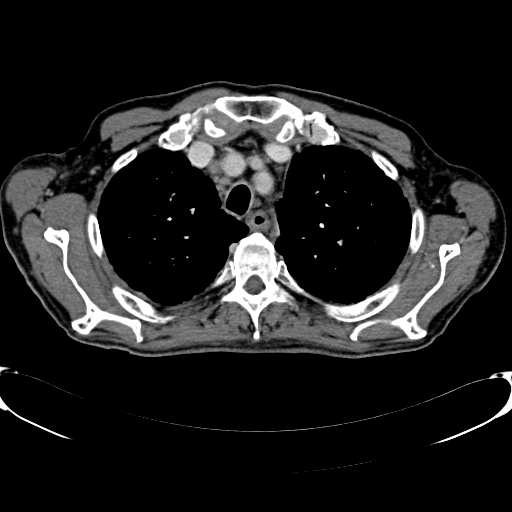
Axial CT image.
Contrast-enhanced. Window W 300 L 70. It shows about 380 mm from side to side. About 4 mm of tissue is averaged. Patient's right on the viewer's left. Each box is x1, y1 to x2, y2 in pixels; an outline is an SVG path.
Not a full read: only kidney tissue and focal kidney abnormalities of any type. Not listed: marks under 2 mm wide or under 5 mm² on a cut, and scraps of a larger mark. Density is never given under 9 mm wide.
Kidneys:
This slice is about 22 cm above the level of the kidneys and shows no kidney.